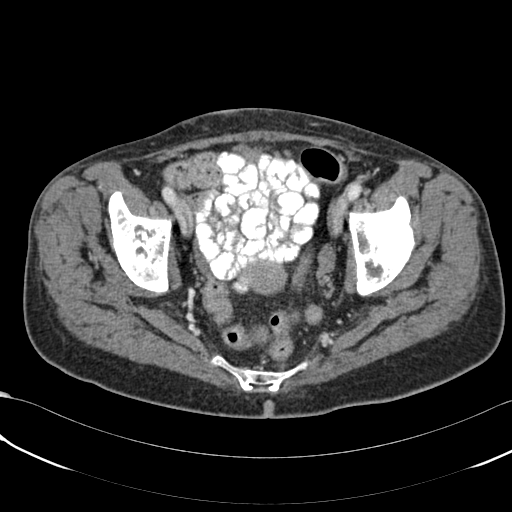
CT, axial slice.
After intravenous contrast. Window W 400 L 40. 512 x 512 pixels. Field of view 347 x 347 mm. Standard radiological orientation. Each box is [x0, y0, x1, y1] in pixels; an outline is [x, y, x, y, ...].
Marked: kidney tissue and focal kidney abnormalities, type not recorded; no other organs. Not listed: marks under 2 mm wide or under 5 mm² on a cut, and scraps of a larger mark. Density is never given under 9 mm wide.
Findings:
This slice is roughly 11 cm below the level of the kidneys and shows no kidney.